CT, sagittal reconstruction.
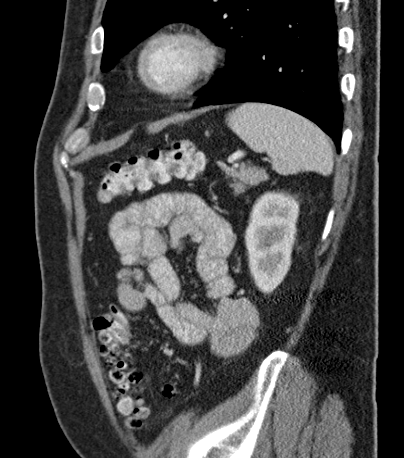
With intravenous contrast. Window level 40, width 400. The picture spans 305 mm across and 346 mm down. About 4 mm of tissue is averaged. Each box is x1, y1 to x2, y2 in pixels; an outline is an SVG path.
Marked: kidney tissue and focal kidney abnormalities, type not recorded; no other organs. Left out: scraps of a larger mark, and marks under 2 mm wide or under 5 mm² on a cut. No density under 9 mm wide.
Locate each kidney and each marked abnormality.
Left kidney x1=244 y1=190 x2=300 y2=296.
No focal abnormality is marked in the left kidney on this image.